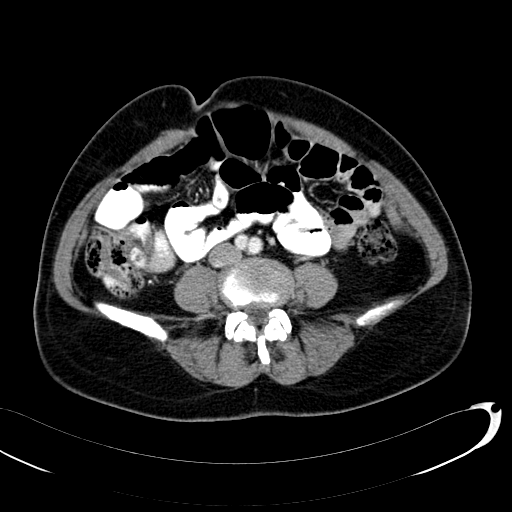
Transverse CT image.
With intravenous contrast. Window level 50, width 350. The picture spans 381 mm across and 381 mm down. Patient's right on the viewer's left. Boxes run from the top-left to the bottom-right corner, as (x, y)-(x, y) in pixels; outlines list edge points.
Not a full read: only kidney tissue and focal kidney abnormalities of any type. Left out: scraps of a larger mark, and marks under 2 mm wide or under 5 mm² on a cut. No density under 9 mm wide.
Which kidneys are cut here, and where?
No kidney is on this slice, which lies less than 3 cm below the level of the kidneys.
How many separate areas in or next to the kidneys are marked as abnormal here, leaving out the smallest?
None.